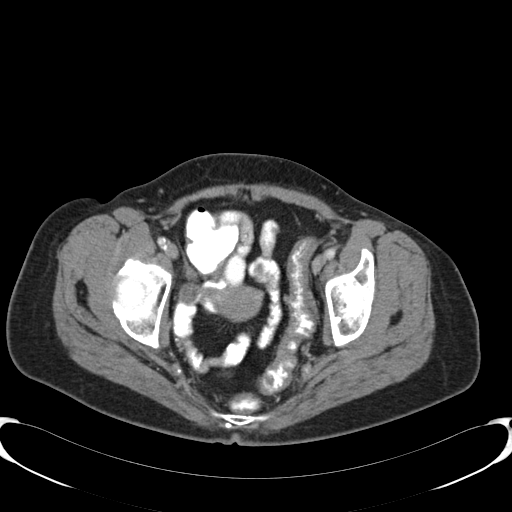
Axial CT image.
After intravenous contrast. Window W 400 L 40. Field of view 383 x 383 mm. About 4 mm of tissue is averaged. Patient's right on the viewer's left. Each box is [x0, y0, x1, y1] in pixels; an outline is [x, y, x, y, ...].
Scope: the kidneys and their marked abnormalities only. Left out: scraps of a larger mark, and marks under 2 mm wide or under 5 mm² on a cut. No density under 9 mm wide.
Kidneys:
This slice is roughly 13 cm below the level of the kidneys and shows no kidney.